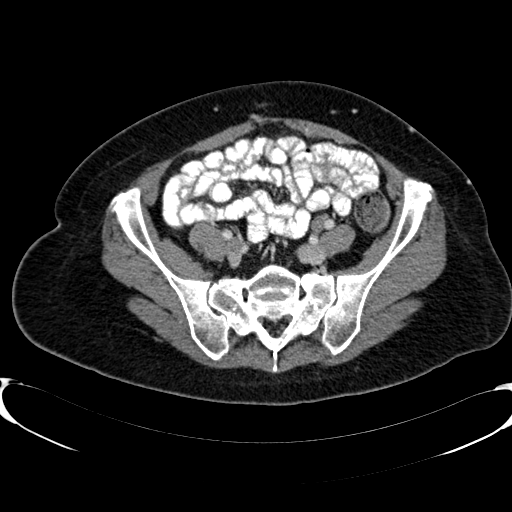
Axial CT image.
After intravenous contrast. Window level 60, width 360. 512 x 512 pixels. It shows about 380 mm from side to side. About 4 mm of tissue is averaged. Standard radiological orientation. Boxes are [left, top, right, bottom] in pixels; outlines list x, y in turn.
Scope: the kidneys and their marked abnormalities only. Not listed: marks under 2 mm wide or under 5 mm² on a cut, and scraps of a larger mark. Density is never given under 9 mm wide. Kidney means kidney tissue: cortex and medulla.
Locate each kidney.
This slice is roughly 8 cm below the level of the kidneys and shows no kidney.
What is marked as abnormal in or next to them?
None.